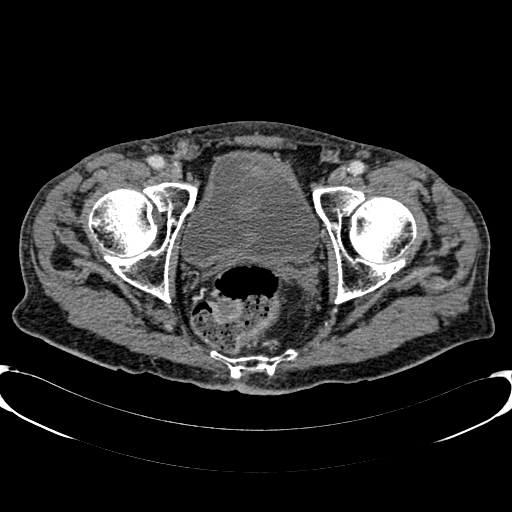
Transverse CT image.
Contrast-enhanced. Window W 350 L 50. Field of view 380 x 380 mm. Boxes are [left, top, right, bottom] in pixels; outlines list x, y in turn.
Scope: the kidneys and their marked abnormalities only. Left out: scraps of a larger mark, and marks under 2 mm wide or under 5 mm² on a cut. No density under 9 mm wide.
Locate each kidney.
The slice lies below the level of the kidneys, by about 19 cm; no kidney tissue is cut.
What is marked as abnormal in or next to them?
None.